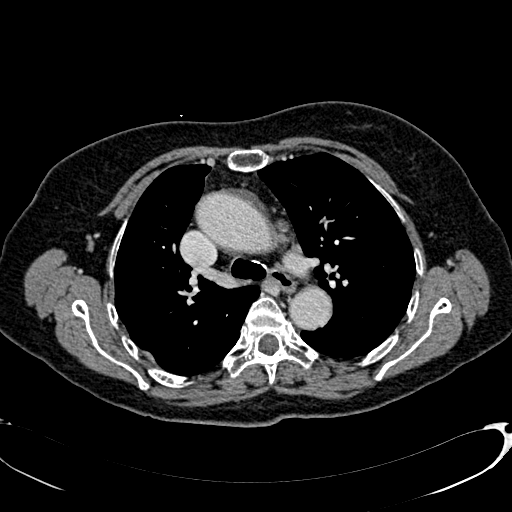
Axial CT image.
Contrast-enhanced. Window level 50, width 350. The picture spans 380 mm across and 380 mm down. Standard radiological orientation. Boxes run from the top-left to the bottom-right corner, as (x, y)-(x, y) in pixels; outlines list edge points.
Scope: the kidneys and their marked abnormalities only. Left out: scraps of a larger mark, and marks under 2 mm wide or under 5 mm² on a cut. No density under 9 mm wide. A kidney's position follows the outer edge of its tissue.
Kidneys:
The slice lies above the level of the kidneys, by roughly 18 cm; no kidney tissue is cut.